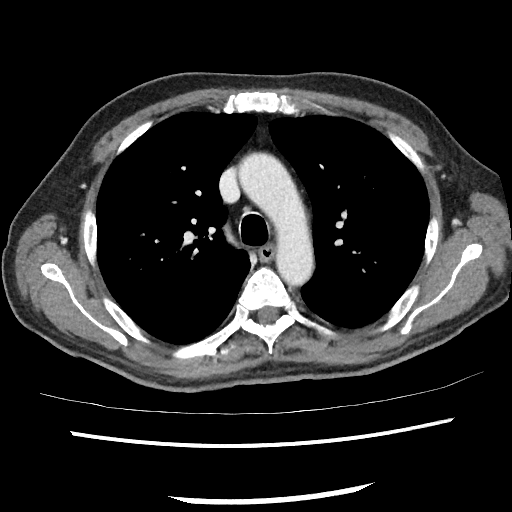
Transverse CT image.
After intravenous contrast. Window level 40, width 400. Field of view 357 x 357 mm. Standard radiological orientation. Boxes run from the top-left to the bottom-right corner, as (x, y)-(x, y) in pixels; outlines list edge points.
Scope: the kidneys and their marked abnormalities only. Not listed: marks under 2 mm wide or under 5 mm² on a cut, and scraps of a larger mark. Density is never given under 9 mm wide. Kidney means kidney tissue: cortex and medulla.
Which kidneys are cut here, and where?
This slice is roughly 17 cm above the level of the kidneys and shows no kidney.
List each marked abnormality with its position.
None.